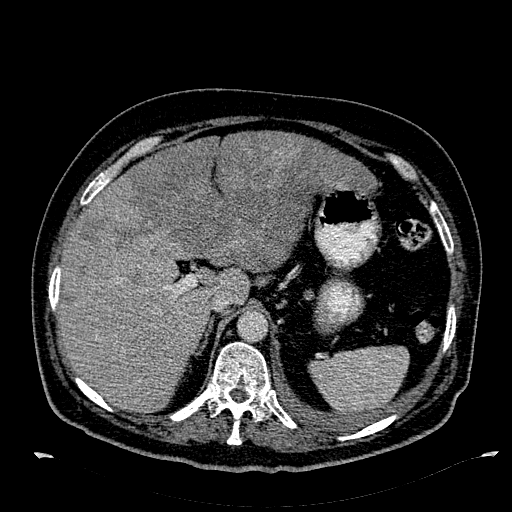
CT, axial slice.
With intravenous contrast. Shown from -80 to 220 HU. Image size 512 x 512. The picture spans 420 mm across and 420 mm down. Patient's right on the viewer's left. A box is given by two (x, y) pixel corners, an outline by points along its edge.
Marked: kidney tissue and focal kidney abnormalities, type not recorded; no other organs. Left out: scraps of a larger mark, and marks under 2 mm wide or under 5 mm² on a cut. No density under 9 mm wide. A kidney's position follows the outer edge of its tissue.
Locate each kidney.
This slice is less than 3 cm above the level of the kidneys and shows no kidney.
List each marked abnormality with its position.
None.